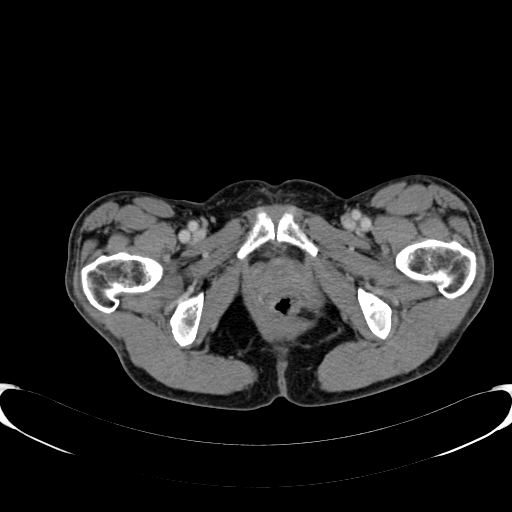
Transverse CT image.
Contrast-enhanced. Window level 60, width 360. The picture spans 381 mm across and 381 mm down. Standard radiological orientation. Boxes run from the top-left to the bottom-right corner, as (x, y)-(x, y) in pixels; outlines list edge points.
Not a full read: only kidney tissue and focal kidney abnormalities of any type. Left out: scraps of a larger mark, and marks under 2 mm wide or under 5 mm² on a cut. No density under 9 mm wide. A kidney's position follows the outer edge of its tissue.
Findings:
This slice is about 16 cm below the level of the kidneys and shows no kidney.